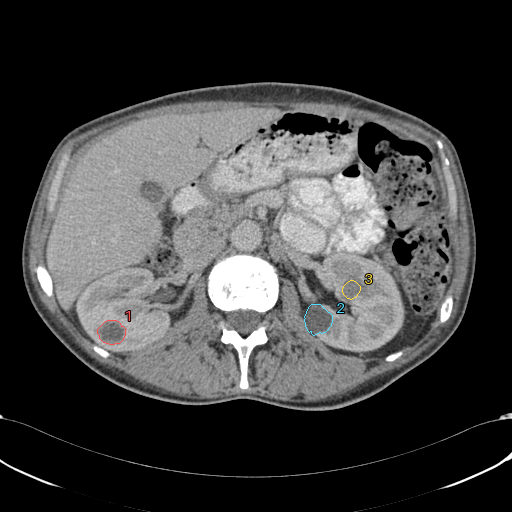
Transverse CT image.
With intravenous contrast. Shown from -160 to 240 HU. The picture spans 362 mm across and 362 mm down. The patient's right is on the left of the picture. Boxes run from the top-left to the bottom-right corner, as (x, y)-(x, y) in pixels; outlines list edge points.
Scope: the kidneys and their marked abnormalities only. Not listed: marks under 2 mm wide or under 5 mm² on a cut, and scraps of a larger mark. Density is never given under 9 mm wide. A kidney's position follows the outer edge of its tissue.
Right kidney tissue: (74, 266)-(172, 353), cut through its middle third. Left kidney tissue: outline (336, 254) (354, 254) (358, 255) (359, 257) (373, 261) (390, 273) (398, 285) (401, 302) (403, 305) (404, 322) (402, 324) (402, 327) (392, 340) (374, 351) (345, 351) (343, 349) (335, 348) (325, 344) (317, 339) (314, 334) (319, 331) (325, 331) (331, 322) (331, 316) (321, 309) (321, 306) (331, 306) (336, 311) (346, 313) (350, 316) (352, 314) (352, 311) (350, 309) (351, 306) (337, 299) (335, 294) (333, 292) (329, 293) (324, 286) (324, 260) (327, 257), cut through its middle third.
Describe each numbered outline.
1. Abnormality of the right kidney, posterior part, 1.8 x 1.5 cm, attenuation near 15 HU, near water density.
2. The left kidney has an abnormality of 2.0 x 1.8 cm, medial part, mean about 5 HU, near water density.
3. Abnormality of the left kidney, anteromedial part, 1.1 x 1.0 cm, mean about 45 HU, hypodense to the adjacent parenchyma (70 HU).